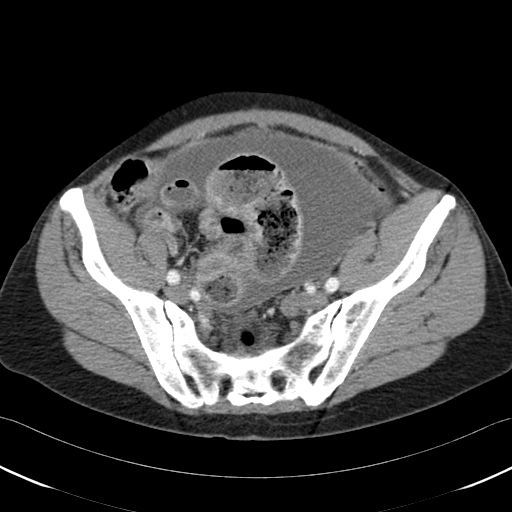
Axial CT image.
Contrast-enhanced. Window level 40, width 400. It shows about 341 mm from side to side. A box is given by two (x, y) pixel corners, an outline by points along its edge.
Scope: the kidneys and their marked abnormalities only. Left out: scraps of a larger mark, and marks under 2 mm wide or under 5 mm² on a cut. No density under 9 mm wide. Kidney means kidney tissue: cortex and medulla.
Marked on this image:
No kidney is on this slice, which lies about 11 cm below the level of the kidneys.